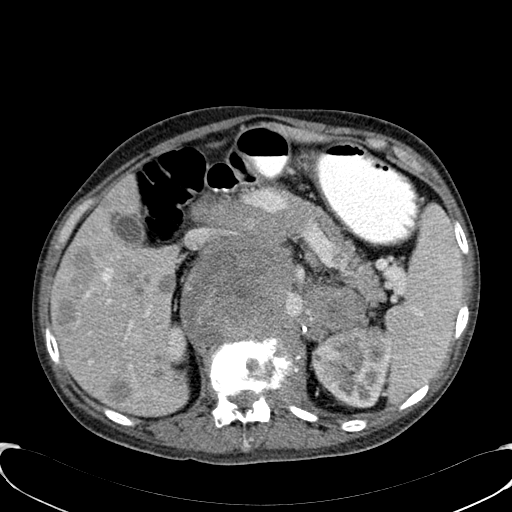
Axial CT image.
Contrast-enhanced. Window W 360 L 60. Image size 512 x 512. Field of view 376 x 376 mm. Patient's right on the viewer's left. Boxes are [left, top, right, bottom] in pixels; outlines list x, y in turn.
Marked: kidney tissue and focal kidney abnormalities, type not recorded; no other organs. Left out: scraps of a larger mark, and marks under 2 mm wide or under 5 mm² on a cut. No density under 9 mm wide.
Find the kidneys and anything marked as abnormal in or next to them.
Right kidney [168, 326, 187, 362], at the level of its upper pole. Left kidney [311, 327, 392, 410], at the level of its upper pole.
[{"finding": "focal lesion", "kidney": "left", "notes": "under 5 mm on this cut", "location": "[315, 354, 321, 361]"}]
No focal abnormality is marked in the right kidney on this image.